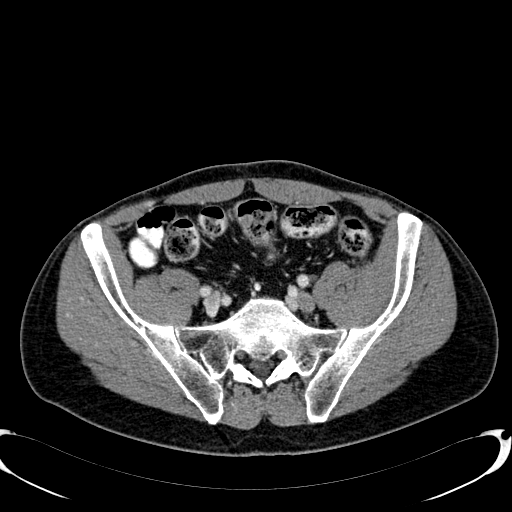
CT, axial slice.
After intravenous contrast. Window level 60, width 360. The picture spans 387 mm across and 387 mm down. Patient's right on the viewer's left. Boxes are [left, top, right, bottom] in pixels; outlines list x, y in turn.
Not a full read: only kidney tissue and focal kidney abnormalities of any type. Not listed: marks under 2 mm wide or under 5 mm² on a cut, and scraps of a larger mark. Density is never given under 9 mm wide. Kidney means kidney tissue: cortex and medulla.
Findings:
The slice lies below the level of the kidney, by roughly 13 cm; no kidney tissue is cut.